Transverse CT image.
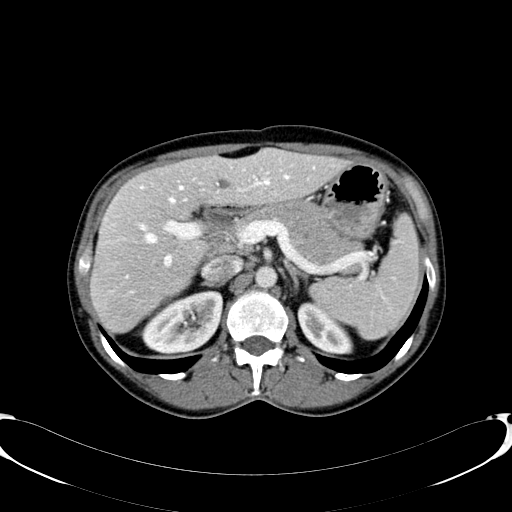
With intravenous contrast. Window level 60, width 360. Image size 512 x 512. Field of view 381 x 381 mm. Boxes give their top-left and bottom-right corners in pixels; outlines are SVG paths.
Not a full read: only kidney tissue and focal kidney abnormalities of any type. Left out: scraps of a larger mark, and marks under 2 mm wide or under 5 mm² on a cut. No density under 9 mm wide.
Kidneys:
Right kidney tissue: x1=142 y1=290 x2=225 y2=355. Left kidney x1=296 y1=302 x2=354 y2=355, cut through its upper pole.
No abnormality is recorded in either kidney on this cut.